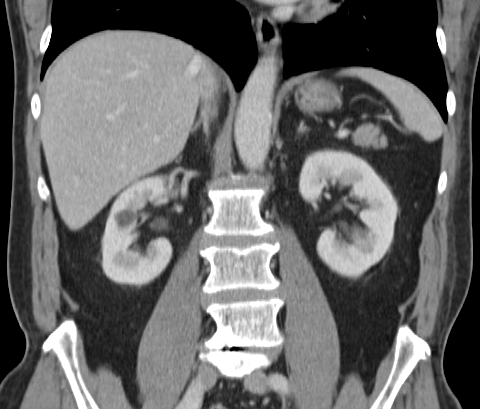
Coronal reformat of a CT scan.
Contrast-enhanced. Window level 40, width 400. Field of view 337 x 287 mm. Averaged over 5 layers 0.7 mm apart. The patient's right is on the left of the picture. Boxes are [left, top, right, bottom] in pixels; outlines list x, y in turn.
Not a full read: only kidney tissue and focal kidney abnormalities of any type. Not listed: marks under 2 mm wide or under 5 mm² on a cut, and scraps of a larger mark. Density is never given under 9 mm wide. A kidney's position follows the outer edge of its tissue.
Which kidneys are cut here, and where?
Right kidney tissue: outline [150, 177, 162, 177, 165, 180, 166, 191, 164, 194, 152, 202, 149, 202, 144, 208, 139, 211, 137, 216, 133, 210, 126, 209, 117, 213, 114, 217, 114, 219, 117, 225, 121, 228, 128, 227, 134, 221, 137, 221, 135, 234, 130, 246, 132, 250, 136, 250, 139, 253, 143, 254, 146, 252, 153, 241, 159, 237, 165, 237, 171, 244, 172, 254, 166, 267, 160, 275, 152, 281, 141, 286, 122, 285, 109, 278, 102, 267, 102, 247, 106, 222, 110, 214, 112, 205, 119, 195, 134, 183, 141, 181, 144, 178]. Left kidney tissue: [297, 148, 399, 280].
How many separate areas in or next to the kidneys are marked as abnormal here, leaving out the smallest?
One.
- 1.6 x 1.4 cm lesion of the right kidney, mid portion, at [113, 208, 138, 229]; about 15 HU inside, darker than the nearby kidney tissue (about 135 HU).
No focal abnormality is marked in the left kidney on this image.